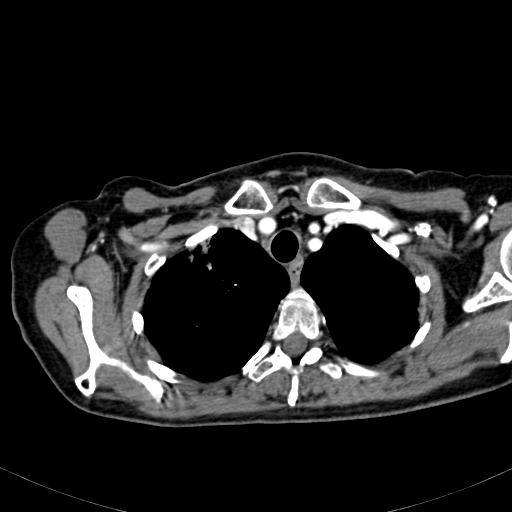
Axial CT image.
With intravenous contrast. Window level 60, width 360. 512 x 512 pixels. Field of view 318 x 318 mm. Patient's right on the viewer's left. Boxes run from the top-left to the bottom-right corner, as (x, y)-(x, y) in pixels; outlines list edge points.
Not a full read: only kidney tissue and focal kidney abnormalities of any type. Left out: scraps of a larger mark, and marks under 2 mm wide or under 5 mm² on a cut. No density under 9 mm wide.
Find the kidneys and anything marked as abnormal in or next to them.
This slice is about 22 cm above the level of the kidneys and shows no kidney.